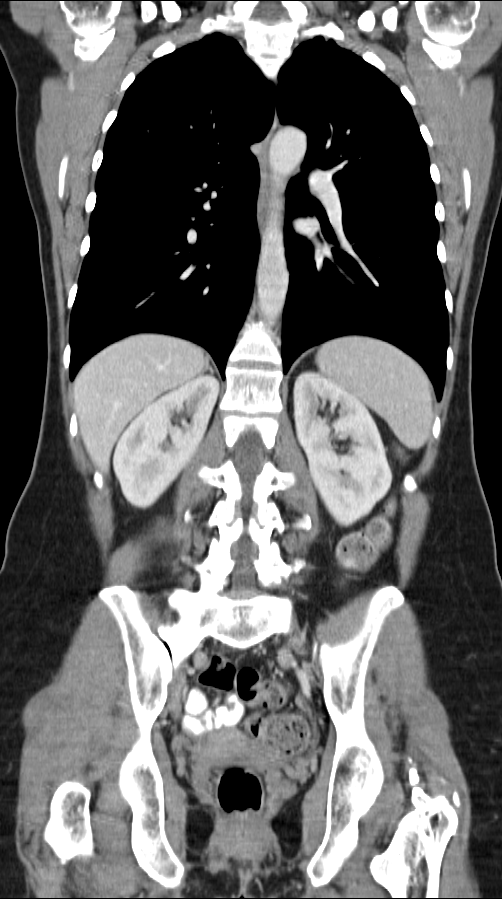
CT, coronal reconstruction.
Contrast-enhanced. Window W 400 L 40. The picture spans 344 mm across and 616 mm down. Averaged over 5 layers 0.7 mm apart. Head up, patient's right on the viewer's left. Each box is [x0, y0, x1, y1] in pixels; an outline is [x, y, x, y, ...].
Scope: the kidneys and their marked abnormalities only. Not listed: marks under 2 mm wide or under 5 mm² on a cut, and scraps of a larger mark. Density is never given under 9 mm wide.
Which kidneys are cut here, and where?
Right kidney tissue: outline [200, 374, 212, 374, 216, 377, 220, 385, 217, 401, 212, 410, 203, 439, 197, 450, 192, 455, 191, 459, 184, 466, 167, 490, 158, 498, 156, 502, 147, 508, 136, 507, 130, 503, 126, 498, 116, 473, 113, 469, 113, 456, 119, 443, 119, 440, 131, 423, 145, 409, 152, 405, 162, 396, 164, 396, 181, 385, 191, 381]. Left kidney tissue: outline [303, 372, 312, 372, 323, 376, 359, 399, 366, 407, 374, 420, 385, 449, 385, 456, 392, 473, 392, 480, 389, 490, 370, 512, 362, 517, 360, 520, 352, 524, 345, 525, 339, 523, 327, 509, 319, 494, 316, 483, 311, 473, 308, 456, 304, 448, 299, 443, 299, 440, 296, 435, 293, 390, 297, 379].
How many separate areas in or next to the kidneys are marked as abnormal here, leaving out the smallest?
None to list on this cut.
No focal abnormality is marked in the right kidney on this image.